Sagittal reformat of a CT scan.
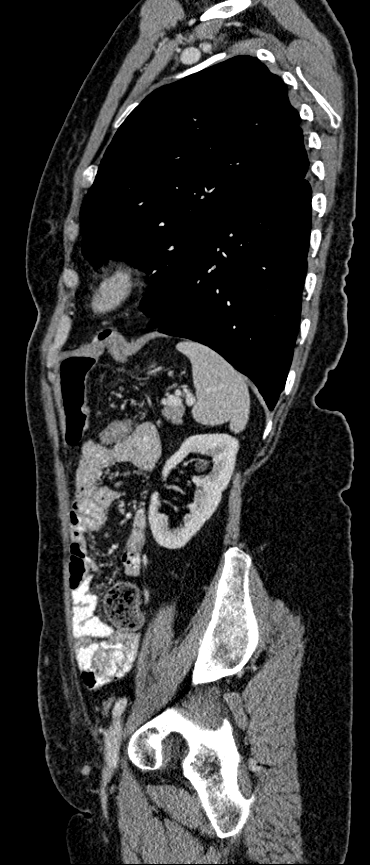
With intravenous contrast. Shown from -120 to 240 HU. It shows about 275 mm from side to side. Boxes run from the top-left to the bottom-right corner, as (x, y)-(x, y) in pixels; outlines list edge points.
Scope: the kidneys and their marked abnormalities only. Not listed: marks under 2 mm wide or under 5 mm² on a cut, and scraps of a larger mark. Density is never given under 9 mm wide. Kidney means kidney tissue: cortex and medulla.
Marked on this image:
Left kidney tissue: (147, 430)-(241, 552).
No focal abnormality is marked in the left kidney on this image.